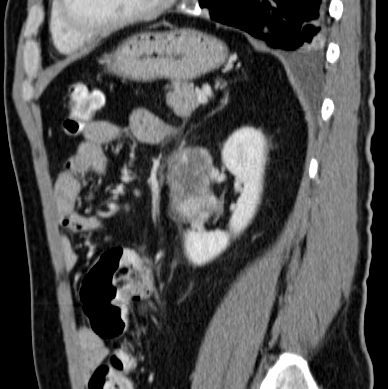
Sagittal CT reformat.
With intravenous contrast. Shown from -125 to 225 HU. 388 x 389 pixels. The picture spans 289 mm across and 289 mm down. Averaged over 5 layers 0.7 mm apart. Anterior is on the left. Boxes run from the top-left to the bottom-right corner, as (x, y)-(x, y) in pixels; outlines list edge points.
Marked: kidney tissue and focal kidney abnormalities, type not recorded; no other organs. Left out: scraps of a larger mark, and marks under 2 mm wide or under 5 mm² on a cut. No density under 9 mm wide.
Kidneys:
Left kidney tissue: outline (245, 126) (256, 127) (264, 134) (267, 154) (262, 183) (261, 198) (257, 205) (256, 217) (236, 237) (232, 238) (228, 242) (227, 247) (214, 259) (202, 264) (193, 263) (189, 261) (187, 258) (184, 249) (185, 232) (190, 228) (187, 224) (192, 225) (207, 222) (206, 229) (204, 230) (206, 232) (214, 232) (216, 230) (224, 230) (225, 232) (229, 227) (230, 217) (235, 208) (237, 199) (239, 197) (240, 188) (245, 186) (242, 182) (235, 181) (233, 175) (226, 167) (222, 156) (223, 148) (230, 135) (234, 131).
- Abnormality of the left kidney, anterior part, 60 x 40 mm, outline (179, 146) (206, 148) (211, 159) (211, 166) (215, 168) (211, 172) (210, 174) (217, 179) (210, 183) (211, 187) (219, 202) (219, 207) (206, 222) (201, 224) (189, 225) (185, 222) (180, 221) (178, 219) (178, 216) (171, 215) (171, 210) (174, 208) (169, 203) (171, 193) (168, 183) (166, 181) (167, 165) (169, 154); mean about 65 HU, hypodense to the adjacent parenchyma (105 HU).